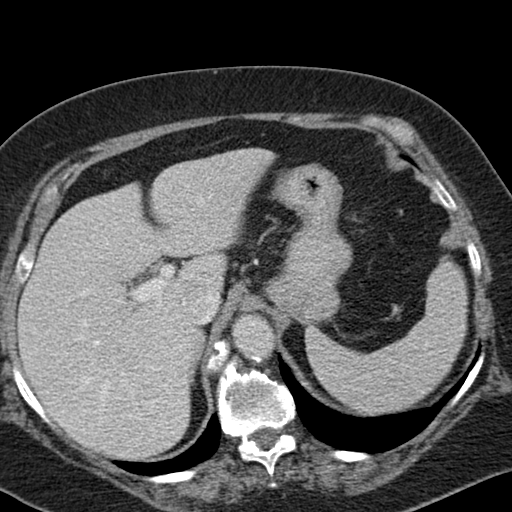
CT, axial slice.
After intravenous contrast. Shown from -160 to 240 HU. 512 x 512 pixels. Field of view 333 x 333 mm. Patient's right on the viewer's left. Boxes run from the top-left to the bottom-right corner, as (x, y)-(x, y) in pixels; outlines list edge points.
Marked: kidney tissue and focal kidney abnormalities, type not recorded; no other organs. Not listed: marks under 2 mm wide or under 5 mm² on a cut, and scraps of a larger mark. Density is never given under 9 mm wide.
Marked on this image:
No kidney is on this slice, which lies less than 3 cm above the level of the kidneys.